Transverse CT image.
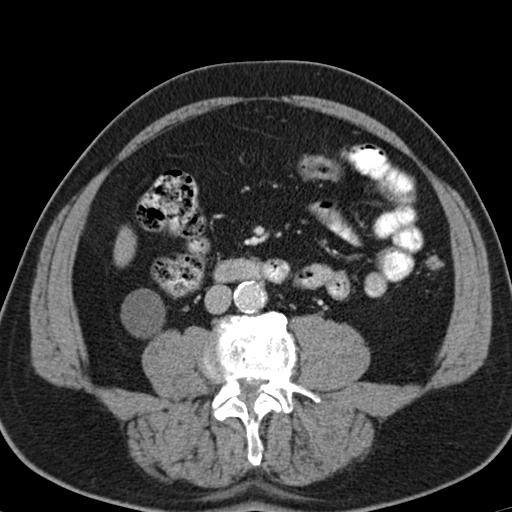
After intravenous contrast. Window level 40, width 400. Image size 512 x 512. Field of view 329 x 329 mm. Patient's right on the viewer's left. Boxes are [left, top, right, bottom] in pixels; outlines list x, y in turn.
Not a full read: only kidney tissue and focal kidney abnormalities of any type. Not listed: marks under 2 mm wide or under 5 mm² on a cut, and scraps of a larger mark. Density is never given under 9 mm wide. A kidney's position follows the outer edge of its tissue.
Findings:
No right kidney tissue is outlined on this cut, only the abnormality. No left kidney on this image.
Abnormality of the right kidney, 3.2 x 2.8 cm, at [120, 288, 166, 339]; attenuation near 10 HU, close to water in density.